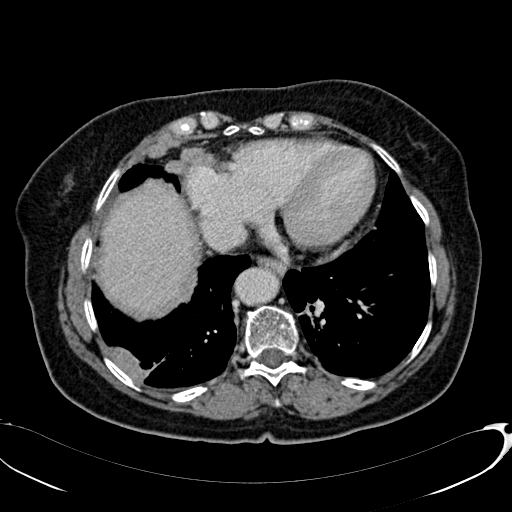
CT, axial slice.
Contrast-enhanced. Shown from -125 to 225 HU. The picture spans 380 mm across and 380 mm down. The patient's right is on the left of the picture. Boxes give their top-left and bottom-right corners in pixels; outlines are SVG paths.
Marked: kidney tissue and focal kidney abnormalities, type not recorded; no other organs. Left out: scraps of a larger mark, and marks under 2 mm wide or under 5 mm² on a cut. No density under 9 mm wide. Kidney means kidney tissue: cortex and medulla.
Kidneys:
This slice is about 7 cm above the level of the kidneys and shows no kidney.